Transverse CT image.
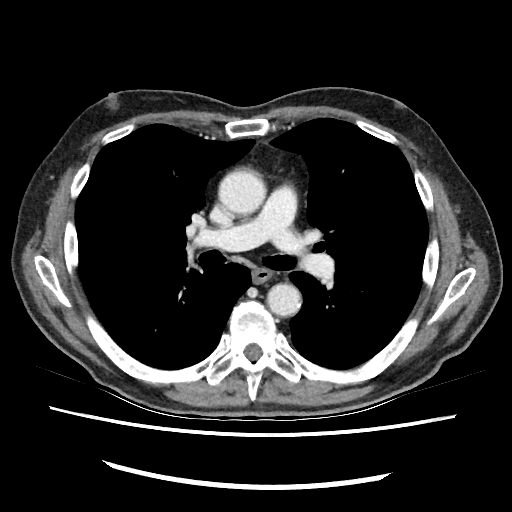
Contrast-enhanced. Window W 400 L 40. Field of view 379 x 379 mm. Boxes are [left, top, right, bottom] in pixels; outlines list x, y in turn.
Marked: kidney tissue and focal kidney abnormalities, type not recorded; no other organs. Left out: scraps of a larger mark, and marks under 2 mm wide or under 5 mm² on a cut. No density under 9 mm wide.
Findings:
This slice is about 16 cm above the level of the kidneys and shows no kidney.